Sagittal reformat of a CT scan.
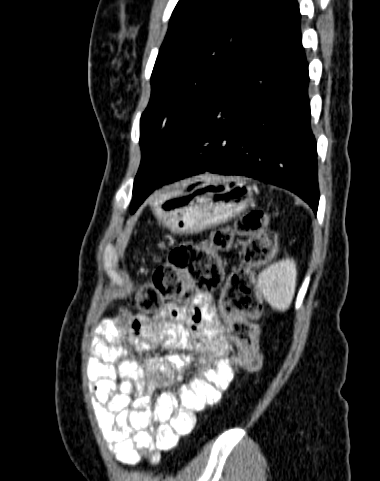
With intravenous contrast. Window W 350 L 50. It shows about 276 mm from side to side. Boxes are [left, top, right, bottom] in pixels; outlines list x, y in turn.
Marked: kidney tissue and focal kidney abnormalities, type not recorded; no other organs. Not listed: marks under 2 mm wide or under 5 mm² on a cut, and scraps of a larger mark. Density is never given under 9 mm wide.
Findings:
Left kidney tissue: outline [283, 260, 292, 260, 295, 263, 296, 287, 289, 308, 287, 310, 274, 310, 269, 302, 257, 293, 253, 285, 259, 275, 267, 266, 271, 264, 276, 264].
No focal abnormality is marked in the left kidney on this image.